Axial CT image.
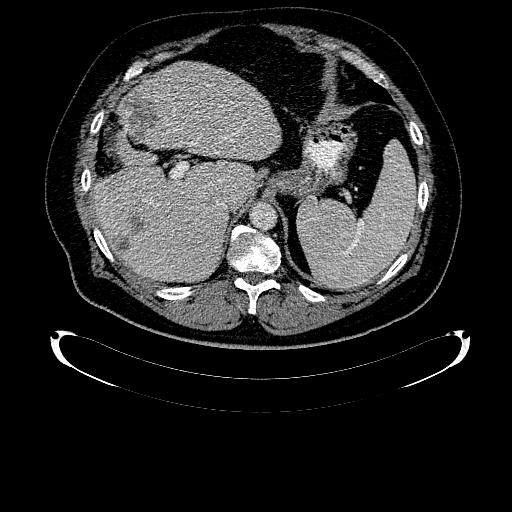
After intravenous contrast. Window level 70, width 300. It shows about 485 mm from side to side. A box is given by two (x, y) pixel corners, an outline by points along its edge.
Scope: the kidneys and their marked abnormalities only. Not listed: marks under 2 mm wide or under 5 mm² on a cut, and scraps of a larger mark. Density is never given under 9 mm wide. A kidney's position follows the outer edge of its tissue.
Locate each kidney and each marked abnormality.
No kidney is on this slice, which lies about 3 cm above the level of the kidneys.